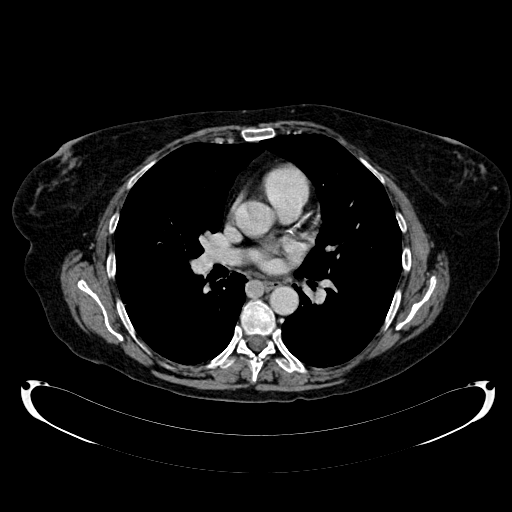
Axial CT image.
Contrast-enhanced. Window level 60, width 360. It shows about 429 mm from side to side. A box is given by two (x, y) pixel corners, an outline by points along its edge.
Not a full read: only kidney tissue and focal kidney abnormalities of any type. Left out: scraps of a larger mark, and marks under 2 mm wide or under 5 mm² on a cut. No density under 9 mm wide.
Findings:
The slice lies above the level of the kidney, by roughly 12 cm; no kidney tissue is cut.